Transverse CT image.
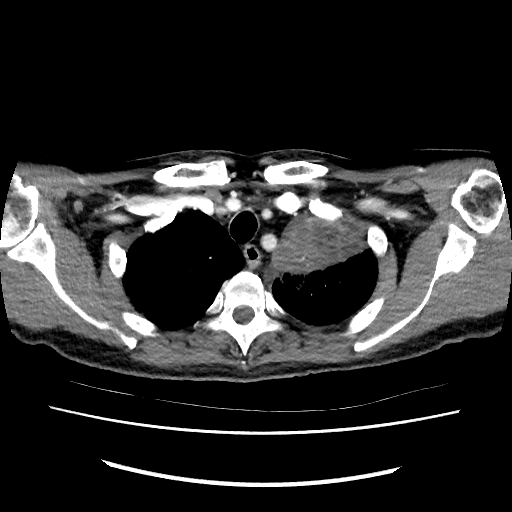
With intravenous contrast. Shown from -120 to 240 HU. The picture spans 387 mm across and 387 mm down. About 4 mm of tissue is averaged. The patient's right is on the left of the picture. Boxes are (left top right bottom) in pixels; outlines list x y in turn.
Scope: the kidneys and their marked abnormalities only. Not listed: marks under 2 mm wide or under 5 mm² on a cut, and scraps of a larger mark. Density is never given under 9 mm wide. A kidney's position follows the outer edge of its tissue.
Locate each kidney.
The slice lies above the level of the kidney, by about 24 cm; no kidney tissue is cut.
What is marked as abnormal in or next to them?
None.